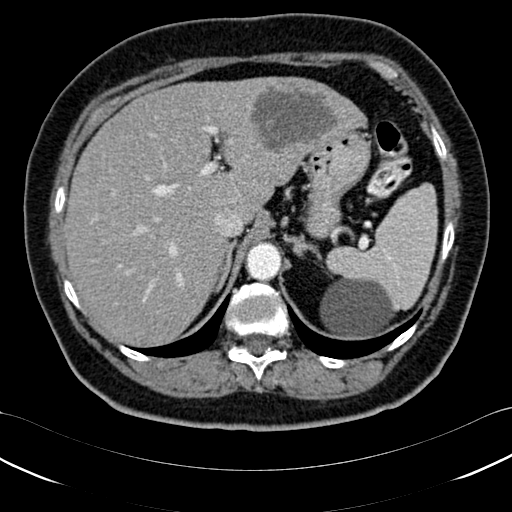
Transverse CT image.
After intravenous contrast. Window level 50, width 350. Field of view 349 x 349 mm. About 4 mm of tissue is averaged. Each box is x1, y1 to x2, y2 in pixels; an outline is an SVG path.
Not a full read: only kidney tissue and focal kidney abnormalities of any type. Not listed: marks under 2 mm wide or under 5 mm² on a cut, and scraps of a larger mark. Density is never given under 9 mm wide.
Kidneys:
No right kidney on this image. On the left, this cut meets only the lesion; it joins the kidney tissue on other slices.
| Finding and side | Description | Size on this cut | Attenuation | Position |
|---|---|---|---|---|
| lesion, left kidney | - | 4.9 x 4.0 cm | attenuation near 5 HU, near water density | outline M363 279H372L376 281L386 294L392 310L388 322L379 330L365 335L342 336L331 333L323 324L320 316L321 303L326 292L333 284L339 281Z |